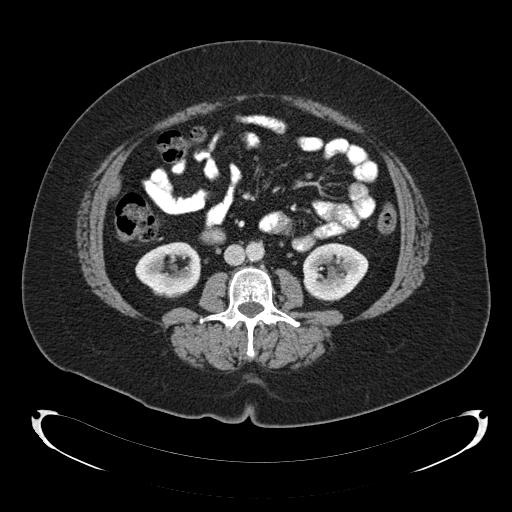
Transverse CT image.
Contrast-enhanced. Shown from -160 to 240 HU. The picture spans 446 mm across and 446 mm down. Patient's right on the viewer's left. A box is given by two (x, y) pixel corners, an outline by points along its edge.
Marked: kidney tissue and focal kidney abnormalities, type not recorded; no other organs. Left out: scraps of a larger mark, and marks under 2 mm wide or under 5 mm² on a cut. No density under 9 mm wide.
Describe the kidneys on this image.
Right kidney (135, 240)-(202, 298). The left renal parenchyma is at (301, 241)-(370, 303).
No focal abnormality is marked in the left kidney on this image.